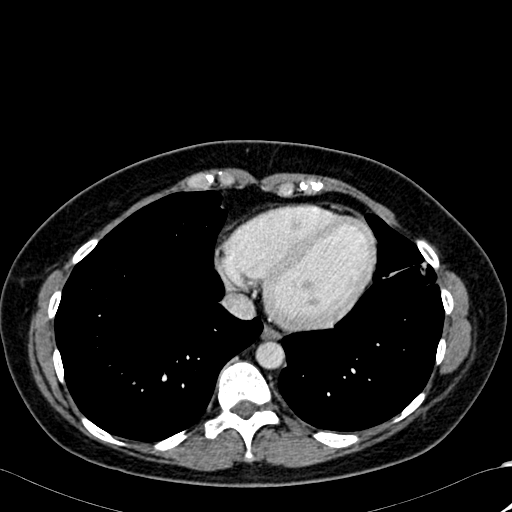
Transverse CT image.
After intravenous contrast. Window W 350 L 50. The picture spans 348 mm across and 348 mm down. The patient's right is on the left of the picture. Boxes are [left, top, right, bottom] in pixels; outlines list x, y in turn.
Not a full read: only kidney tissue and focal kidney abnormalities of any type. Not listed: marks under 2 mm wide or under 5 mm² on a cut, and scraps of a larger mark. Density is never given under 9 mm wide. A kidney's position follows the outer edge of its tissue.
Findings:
The slice lies above the level of the kidneys, by roughly 6 cm; no kidney tissue is cut.